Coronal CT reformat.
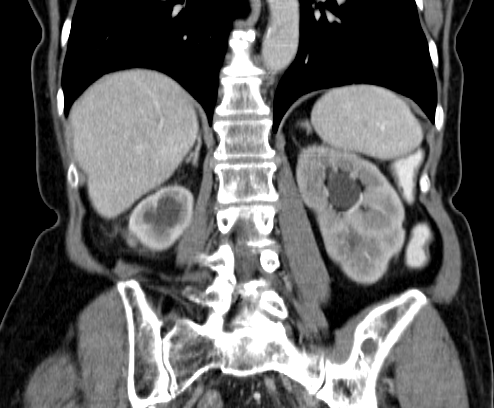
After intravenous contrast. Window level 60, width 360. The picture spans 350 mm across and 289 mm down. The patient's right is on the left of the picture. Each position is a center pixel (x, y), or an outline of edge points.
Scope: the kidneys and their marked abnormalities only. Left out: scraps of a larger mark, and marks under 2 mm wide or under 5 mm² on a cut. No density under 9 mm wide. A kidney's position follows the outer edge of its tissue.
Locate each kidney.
Right kidney tissue: outline (170, 184) (177, 186) (184, 186) (193, 195) (193, 213) (189, 220) (189, 227) (183, 232) (183, 234) (174, 244) (167, 251) (164, 252) (152, 251) (150, 248) (144, 245) (133, 245) (130, 241) (129, 235) (129, 223) (132, 212) (143, 199) (145, 199) (162, 187) (168, 186). Left kidney tissue: outline (312, 145) (323, 145) (337, 151) (354, 153) (357, 156) (367, 161) (370, 161) (381, 171) (390, 182) (403, 204) (403, 226) (405, 231) (404, 245) (400, 253) (391, 260) (388, 269) (382, 279) (374, 284) (359, 284) (344, 274) (341, 268) (334, 262) (328, 254) (315, 213) (304, 203) (296, 177) (297, 161) (301, 152) (305, 148).
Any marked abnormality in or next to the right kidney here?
No. The right kidney shows no marked abnormality here.
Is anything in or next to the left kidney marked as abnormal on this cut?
No. The left kidney shows no marked abnormality here.